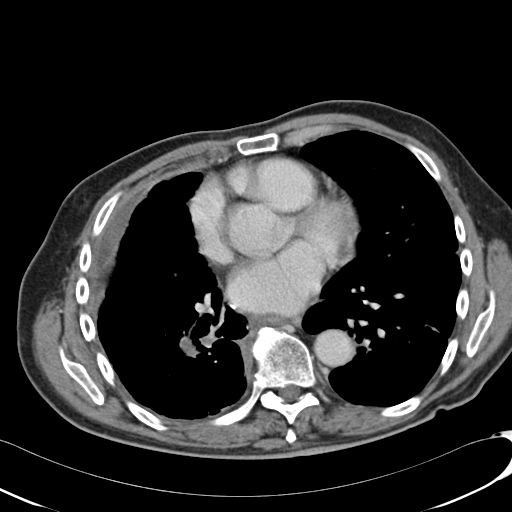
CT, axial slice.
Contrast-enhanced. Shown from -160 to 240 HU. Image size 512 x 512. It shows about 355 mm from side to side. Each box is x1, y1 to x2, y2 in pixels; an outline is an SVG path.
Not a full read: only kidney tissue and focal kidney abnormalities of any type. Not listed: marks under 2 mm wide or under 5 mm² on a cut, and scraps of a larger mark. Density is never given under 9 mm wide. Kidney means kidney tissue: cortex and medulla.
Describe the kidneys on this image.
The slice lies above the level of the kidneys, by about 10 cm; no kidney tissue is cut.